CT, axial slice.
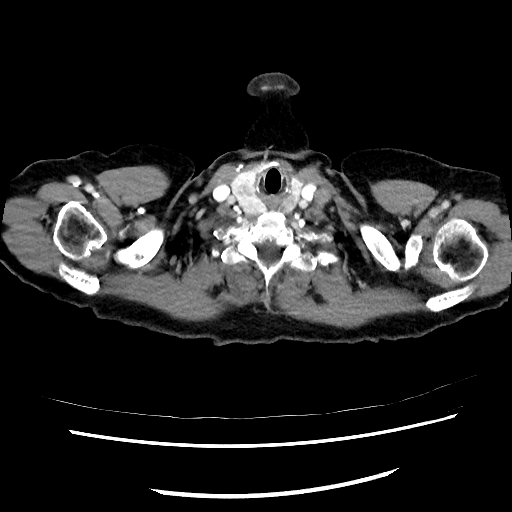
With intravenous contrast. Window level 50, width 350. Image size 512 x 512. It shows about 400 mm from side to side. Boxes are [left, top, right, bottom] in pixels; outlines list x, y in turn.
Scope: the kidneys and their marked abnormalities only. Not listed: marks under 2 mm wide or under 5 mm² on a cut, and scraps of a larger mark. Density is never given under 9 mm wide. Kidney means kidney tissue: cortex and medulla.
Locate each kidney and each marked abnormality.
This slice is roughly 25 cm above the level of the kidneys and shows no kidney.